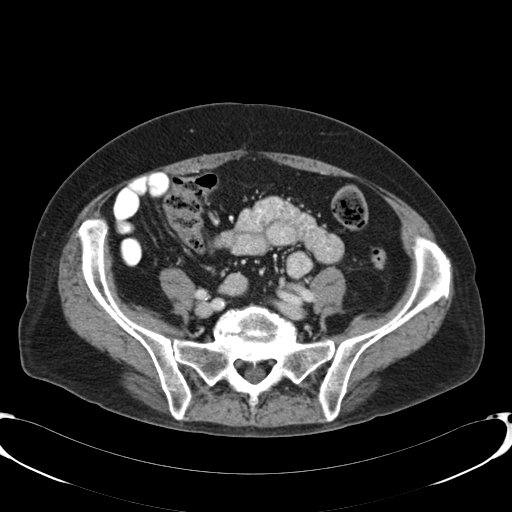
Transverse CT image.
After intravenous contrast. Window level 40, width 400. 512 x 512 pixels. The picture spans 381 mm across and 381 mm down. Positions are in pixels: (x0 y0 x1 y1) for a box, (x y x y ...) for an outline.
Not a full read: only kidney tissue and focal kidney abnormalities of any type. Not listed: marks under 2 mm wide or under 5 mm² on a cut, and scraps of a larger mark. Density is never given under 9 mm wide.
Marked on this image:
The slice lies below the level of the kidney, by roughly 3 cm; no kidney tissue is cut.